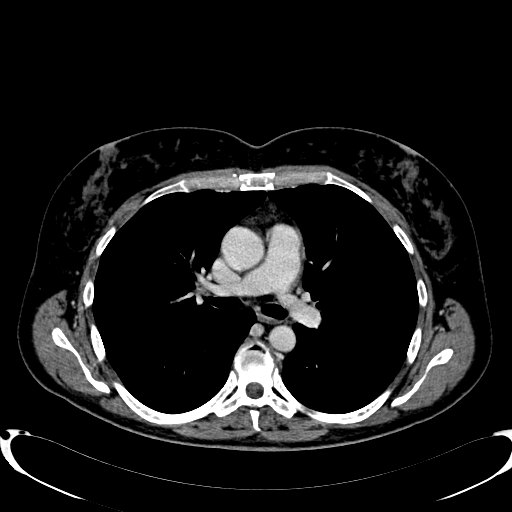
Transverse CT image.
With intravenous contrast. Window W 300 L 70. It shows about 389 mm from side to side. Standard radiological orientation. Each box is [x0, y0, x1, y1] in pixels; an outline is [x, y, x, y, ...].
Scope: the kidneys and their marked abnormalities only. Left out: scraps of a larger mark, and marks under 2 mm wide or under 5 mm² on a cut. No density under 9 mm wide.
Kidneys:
This slice is about 14 cm above the level of the kidneys and shows no kidney.